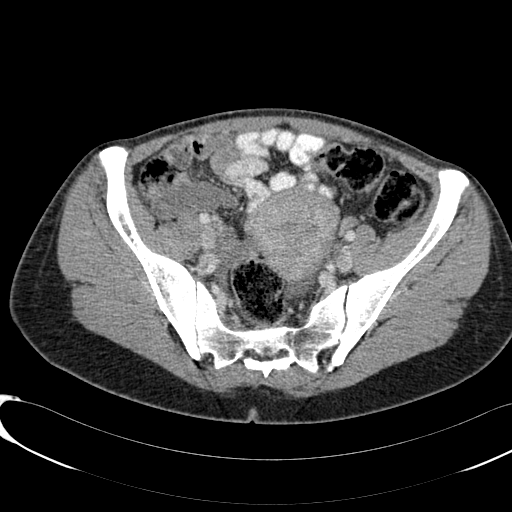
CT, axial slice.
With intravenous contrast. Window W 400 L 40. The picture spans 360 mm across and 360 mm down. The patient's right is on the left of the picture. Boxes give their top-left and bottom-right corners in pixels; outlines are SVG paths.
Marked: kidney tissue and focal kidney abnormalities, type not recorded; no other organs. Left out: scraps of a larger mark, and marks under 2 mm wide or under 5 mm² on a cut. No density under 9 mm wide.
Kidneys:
This slice is about 9 cm below the level of the kidneys and shows no kidney.